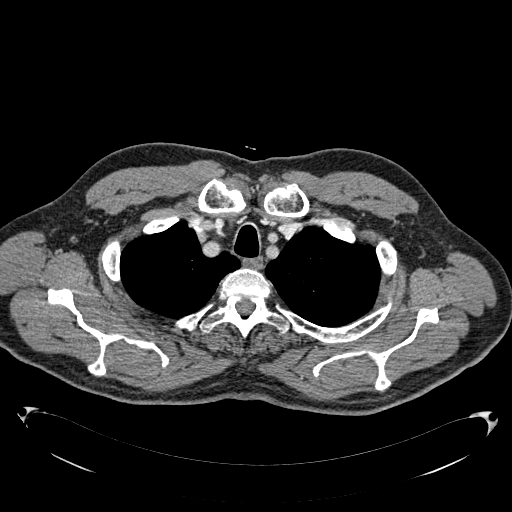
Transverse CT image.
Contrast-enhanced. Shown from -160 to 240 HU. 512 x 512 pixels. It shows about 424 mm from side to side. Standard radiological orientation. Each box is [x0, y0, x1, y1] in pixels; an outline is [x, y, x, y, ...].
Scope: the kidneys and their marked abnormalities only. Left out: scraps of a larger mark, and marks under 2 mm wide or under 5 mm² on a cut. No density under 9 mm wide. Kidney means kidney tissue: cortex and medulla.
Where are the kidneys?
The slice lies above the level of the kidney, by roughly 24 cm; no kidney tissue is cut.
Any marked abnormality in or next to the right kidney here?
No.
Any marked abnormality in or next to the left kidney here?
No.